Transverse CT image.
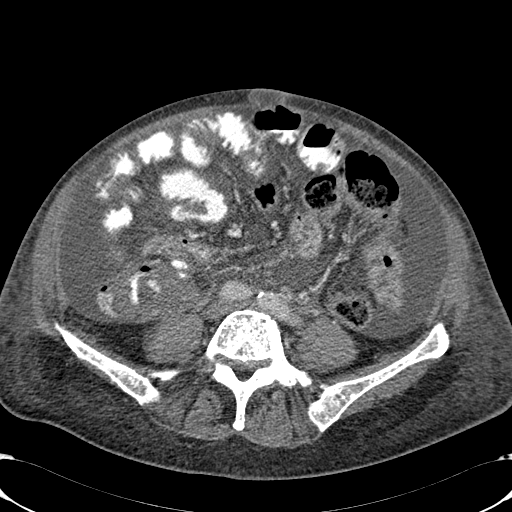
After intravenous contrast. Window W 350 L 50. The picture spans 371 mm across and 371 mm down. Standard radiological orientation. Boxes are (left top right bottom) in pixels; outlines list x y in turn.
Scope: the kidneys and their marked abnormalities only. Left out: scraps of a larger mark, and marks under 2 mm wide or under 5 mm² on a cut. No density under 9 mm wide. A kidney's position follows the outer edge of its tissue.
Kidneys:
No kidney is on this slice, which lies less than 3 cm below the level of the kidneys.